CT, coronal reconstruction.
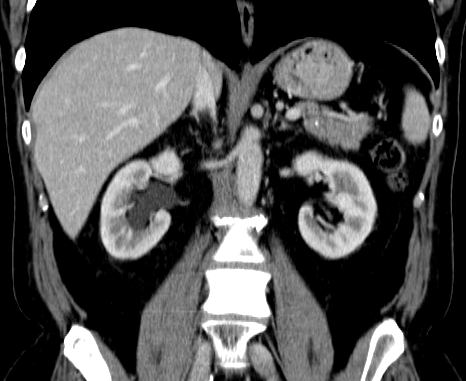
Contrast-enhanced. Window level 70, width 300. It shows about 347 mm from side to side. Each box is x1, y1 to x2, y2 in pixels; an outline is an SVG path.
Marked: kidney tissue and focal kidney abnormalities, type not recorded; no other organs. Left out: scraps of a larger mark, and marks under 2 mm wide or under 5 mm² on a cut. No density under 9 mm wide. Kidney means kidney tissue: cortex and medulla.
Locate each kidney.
Right kidney tissue: outline M167 150L173 151L180 160V174L173 178L163 177L153 173L145 187L135 189L129 202L130 207L126 213L127 221L130 227L137 232L142 230L149 224L150 216L154 212L160 209H165L170 215V224L168 231L150 252L138 260H116L104 248L100 236L101 205L107 187L116 172L120 168L124 167L126 164L134 160H149L155 158Z. Left kidney tissue: outline M306 153H315L324 158L346 160L356 165L364 173L368 180L374 198L376 200L377 214L372 231L360 248L352 252L349 256H346L338 260L326 259L317 252H315L306 243L299 231L298 215L299 210L304 204H309L312 207L314 214L321 219L319 224L327 230L332 231L342 220V215L340 211L330 204L326 199V194L329 191V188L323 173L320 171H314L304 173L300 175L293 167L294 160L302 154Z.
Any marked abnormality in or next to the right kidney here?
No. No focal lesion is recorded in the right kidney on this cut.
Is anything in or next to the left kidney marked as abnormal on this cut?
No. No focal lesion is recorded in the left kidney on this cut.